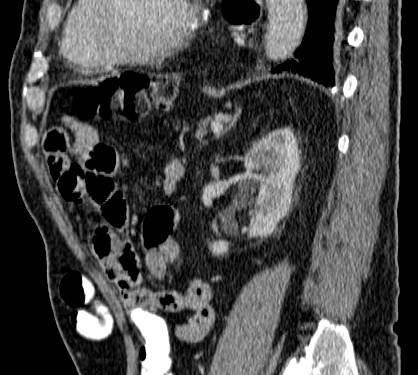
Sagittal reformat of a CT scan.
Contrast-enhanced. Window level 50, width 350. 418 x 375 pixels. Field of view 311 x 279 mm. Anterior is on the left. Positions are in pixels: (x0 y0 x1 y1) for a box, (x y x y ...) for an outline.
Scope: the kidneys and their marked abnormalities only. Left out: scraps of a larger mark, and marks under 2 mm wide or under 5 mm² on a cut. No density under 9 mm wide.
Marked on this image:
Left kidney tissue: in two parts, outline (209 240 228 240 229 245 227 247 226 252 219 256 214 256 211 254 212 251 211 243) and outline (281 127 292 128 292 132 297 138 298 146 300 149 299 160 301 165 296 172 288 213 279 221 269 236 265 236 263 238 253 238 251 236 248 236 251 229 251 216 255 207 255 202 260 184 267 178 269 173 265 169 248 169 245 167 246 159 249 154 249 151 263 137 272 131 280 129).
No focal abnormality is marked in the left kidney on this image.